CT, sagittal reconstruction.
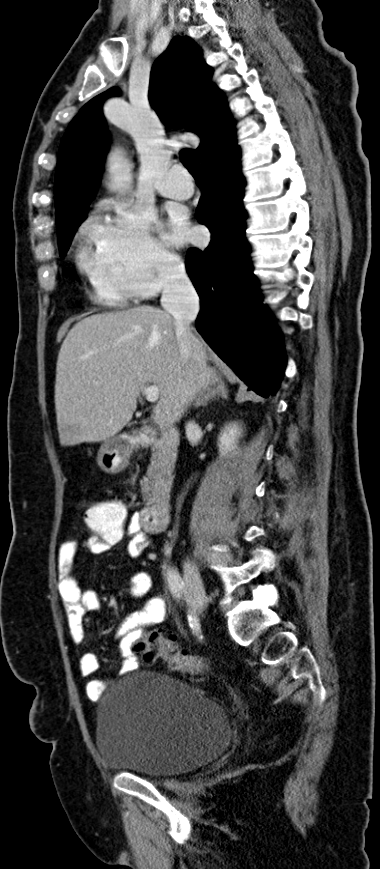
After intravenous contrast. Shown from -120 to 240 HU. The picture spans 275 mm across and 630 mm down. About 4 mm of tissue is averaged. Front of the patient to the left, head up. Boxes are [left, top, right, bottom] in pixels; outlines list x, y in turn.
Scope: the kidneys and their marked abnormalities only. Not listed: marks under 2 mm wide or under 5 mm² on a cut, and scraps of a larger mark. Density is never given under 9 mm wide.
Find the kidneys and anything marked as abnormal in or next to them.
The right renal parenchyma is at [216, 420, 247, 456].
No focal abnormality is marked in the right kidney on this image.